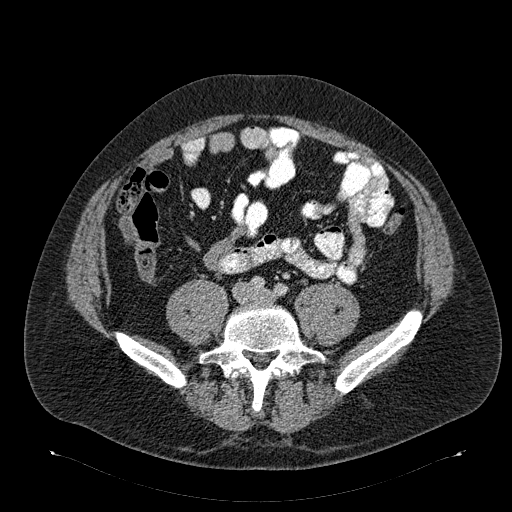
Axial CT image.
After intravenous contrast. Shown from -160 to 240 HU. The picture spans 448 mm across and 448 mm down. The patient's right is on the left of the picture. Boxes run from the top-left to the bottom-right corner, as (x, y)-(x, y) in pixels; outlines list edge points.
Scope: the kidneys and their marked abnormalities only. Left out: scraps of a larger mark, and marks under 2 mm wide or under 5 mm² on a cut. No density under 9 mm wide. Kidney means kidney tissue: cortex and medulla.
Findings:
The slice lies below the level of the kidneys, by about 6 cm; no kidney tissue is cut.